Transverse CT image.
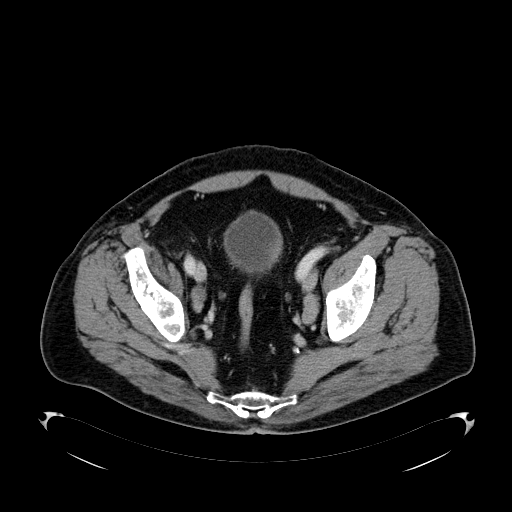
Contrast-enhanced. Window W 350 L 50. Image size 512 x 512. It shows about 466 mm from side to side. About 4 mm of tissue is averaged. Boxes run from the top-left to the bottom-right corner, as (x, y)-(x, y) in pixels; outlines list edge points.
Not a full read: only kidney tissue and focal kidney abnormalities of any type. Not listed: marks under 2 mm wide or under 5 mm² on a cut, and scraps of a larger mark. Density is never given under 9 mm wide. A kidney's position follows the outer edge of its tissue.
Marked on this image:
The slice lies below the level of the kidneys, by roughly 16 cm; no kidney tissue is cut.